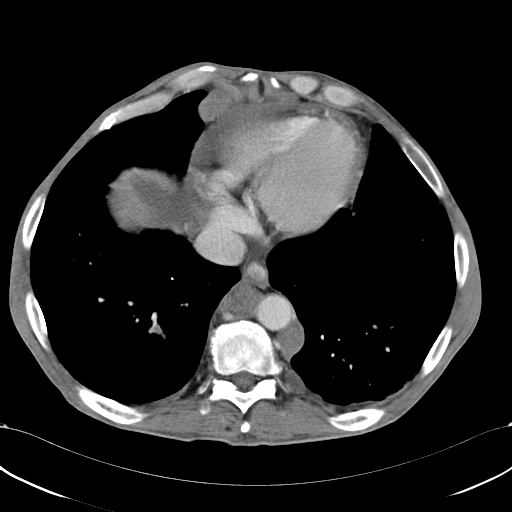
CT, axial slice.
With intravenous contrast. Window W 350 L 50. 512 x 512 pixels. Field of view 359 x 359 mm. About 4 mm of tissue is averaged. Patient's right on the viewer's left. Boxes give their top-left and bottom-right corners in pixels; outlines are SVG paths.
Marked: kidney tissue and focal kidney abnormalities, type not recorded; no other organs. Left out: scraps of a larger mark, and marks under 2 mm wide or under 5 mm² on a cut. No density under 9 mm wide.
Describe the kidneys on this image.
The slice lies above the level of the kidney, by about 10 cm; no kidney tissue is cut.